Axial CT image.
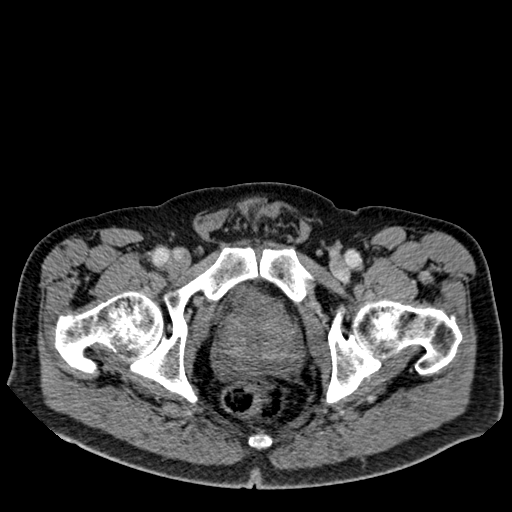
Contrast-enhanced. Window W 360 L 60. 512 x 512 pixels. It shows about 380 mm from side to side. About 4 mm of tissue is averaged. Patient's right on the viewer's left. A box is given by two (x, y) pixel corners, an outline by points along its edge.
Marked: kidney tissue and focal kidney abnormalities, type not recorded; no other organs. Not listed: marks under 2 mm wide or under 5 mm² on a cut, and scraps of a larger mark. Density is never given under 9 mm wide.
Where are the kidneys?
The slice lies below the level of the kidney, by roughly 17 cm; no kidney tissue is cut.
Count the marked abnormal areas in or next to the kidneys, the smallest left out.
None.